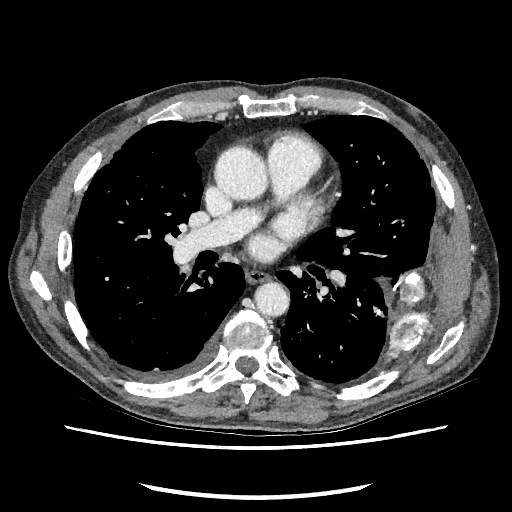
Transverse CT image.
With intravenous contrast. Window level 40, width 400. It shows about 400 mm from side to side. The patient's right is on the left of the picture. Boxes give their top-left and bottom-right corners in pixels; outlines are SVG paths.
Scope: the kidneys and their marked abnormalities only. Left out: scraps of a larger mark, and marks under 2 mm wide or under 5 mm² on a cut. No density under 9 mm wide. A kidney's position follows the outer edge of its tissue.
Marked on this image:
The slice lies above the level of the kidneys, by about 11 cm; no kidney tissue is cut.